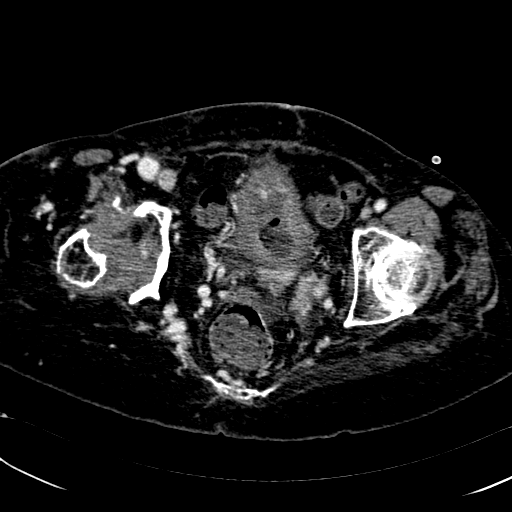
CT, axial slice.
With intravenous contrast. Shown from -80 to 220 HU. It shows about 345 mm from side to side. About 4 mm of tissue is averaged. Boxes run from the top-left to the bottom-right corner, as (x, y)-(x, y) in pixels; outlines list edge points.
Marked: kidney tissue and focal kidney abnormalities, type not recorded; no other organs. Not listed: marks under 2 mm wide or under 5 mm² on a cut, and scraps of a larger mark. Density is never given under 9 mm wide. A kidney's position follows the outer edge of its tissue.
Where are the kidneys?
No kidney is on this slice, which lies about 16 cm below the level of the kidney.
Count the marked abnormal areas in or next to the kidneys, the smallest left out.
None.